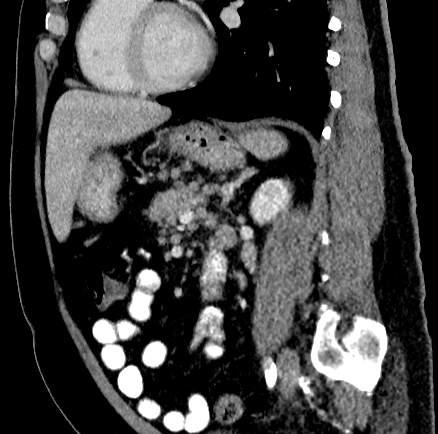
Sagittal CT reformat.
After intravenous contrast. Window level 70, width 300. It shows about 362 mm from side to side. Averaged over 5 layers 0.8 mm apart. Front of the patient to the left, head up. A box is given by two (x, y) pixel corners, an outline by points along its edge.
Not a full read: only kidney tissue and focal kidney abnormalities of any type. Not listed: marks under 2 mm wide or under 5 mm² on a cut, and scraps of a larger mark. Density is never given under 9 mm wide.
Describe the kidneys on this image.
Left kidney tissue: (248, 178)-(292, 224).
The left kidney shows no marked focal abnormality here.